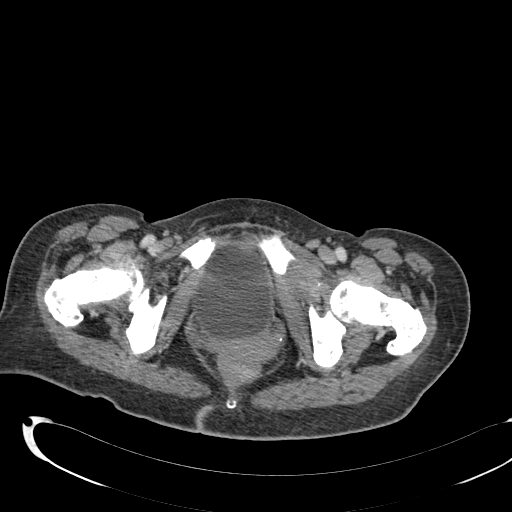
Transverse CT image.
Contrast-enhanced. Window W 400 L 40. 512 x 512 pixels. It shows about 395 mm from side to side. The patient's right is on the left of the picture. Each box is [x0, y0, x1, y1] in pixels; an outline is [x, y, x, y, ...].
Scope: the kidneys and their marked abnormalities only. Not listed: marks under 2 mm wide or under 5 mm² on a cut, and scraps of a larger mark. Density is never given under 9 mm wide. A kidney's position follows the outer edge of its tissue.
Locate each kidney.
No kidney is on this slice, which lies about 16 cm below the level of the kidneys.
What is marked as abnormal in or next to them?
None.